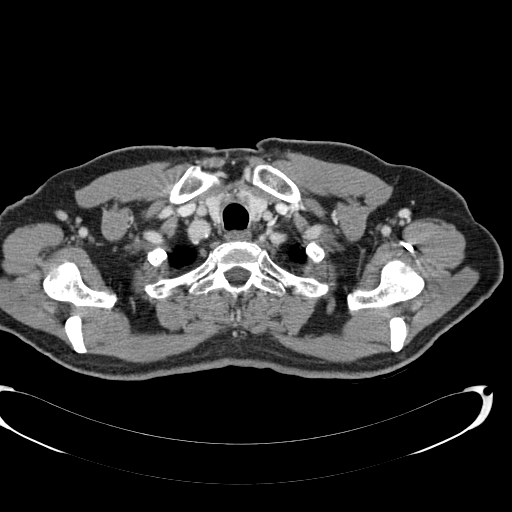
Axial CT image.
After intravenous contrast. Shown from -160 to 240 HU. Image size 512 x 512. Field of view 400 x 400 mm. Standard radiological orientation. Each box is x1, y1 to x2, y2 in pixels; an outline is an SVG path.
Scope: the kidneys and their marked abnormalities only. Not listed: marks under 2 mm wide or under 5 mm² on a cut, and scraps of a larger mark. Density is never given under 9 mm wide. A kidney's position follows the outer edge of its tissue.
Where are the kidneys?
No kidney is on this slice, which lies about 29 cm above the level of the kidney.
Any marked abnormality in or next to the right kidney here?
No.
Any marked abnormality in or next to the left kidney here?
No.